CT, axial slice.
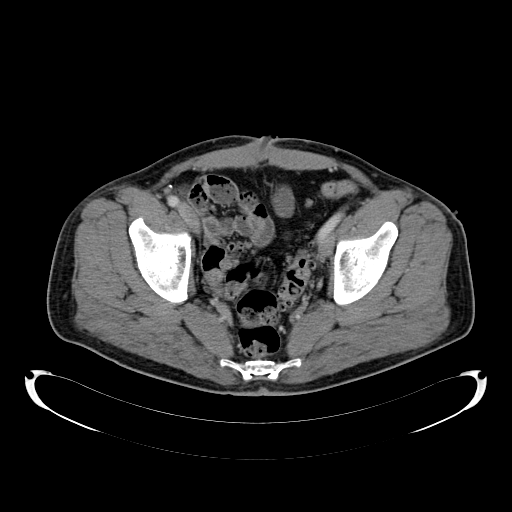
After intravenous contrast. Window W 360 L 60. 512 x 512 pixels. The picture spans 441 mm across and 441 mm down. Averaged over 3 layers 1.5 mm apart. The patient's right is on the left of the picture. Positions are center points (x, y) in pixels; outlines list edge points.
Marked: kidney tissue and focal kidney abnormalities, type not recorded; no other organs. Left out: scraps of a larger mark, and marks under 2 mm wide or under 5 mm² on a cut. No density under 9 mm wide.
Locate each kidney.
No kidney is on this slice, which lies roughly 12 cm below the level of the kidneys.
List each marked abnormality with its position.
None.